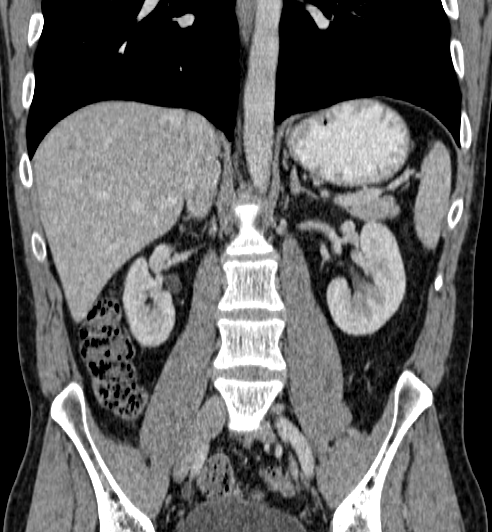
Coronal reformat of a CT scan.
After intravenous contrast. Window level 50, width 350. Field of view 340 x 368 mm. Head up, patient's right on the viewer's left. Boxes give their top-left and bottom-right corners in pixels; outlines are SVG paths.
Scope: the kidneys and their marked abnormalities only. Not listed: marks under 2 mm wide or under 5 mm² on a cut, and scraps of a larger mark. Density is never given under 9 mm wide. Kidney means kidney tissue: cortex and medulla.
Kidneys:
Right kidney tissue: x1=122 y1=256 x2=177 y2=349. Left kidney tissue: x1=325 y1=221 x2=407 y2=338.
No abnormality is recorded in either kidney on this cut.